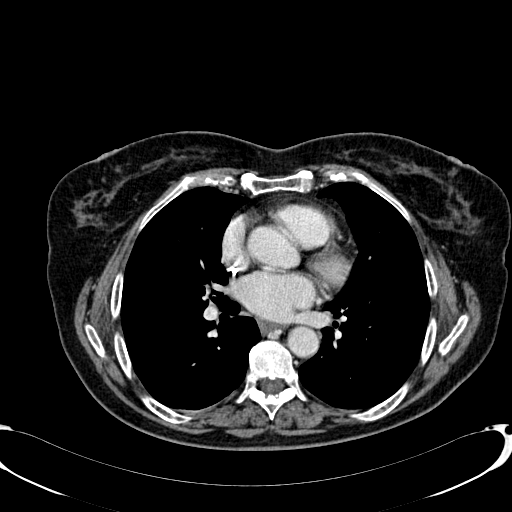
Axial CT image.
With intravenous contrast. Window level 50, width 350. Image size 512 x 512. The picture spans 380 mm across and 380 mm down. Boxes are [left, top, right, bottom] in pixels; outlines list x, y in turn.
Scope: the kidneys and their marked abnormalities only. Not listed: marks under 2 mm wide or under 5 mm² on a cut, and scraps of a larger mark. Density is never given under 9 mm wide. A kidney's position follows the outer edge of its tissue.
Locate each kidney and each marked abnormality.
This slice is about 12 cm above the level of the kidneys and shows no kidney.